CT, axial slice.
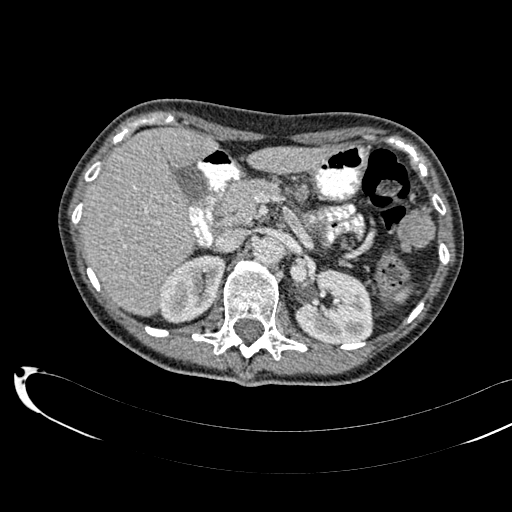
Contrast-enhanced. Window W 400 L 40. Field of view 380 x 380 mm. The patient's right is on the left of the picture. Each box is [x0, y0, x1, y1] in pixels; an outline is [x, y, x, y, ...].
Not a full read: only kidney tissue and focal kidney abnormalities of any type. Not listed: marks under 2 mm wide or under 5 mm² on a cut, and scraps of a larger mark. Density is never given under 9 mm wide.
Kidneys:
Right kidney [157, 254, 226, 325], cut through its upper pole. Left kidney [293, 269, 375, 346], cut through its mid portion.
No abnormality is recorded in either kidney on this cut.